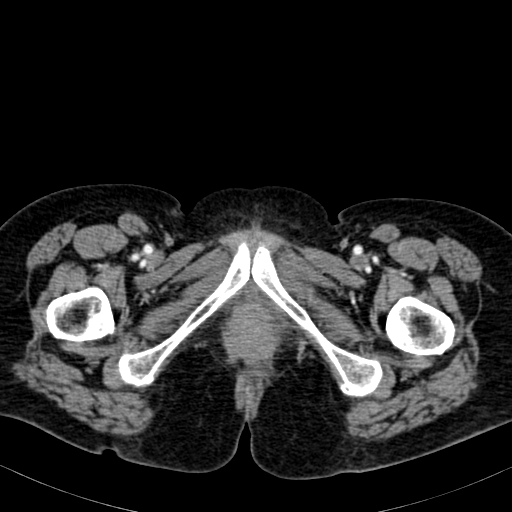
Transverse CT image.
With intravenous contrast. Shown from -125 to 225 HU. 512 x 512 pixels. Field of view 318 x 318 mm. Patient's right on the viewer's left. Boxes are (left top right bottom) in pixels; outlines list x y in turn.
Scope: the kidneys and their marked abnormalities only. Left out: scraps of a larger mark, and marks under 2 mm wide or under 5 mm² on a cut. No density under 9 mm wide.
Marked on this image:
No kidney is on this slice, which lies roughly 23 cm below the level of the kidneys.